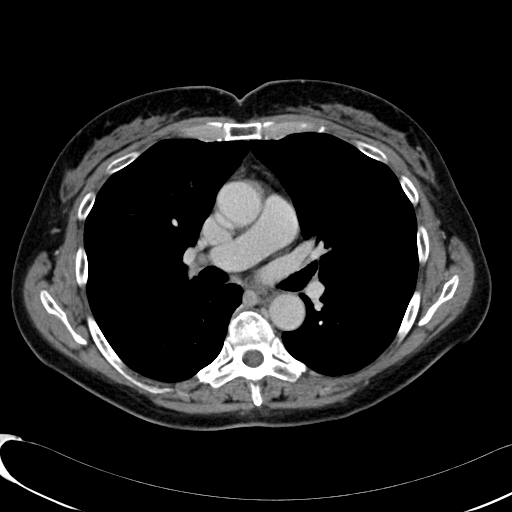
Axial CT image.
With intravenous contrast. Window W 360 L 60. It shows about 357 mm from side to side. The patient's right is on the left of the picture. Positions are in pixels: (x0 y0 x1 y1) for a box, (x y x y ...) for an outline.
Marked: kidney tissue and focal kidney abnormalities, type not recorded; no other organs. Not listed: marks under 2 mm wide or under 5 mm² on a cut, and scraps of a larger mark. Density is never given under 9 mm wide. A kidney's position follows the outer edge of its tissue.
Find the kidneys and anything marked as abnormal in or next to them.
This slice is about 15 cm above the level of the kidneys and shows no kidney.